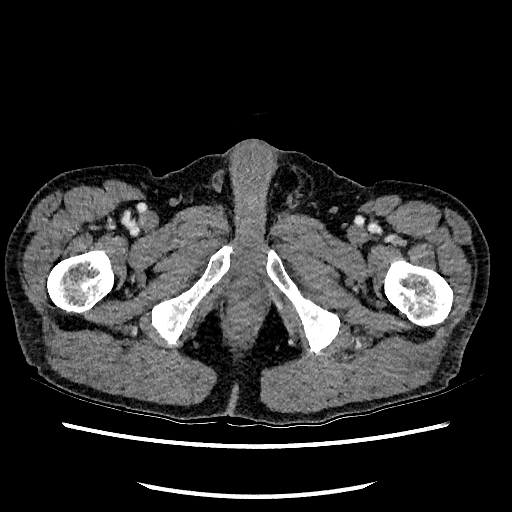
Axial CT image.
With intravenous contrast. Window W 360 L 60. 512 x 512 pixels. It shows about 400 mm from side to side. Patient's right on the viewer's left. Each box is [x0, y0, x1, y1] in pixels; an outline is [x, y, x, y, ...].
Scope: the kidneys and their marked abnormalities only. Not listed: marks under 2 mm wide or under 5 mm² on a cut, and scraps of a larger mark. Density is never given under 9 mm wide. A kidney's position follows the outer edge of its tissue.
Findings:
No kidney is on this slice, which lies about 23 cm below the level of the kidneys.